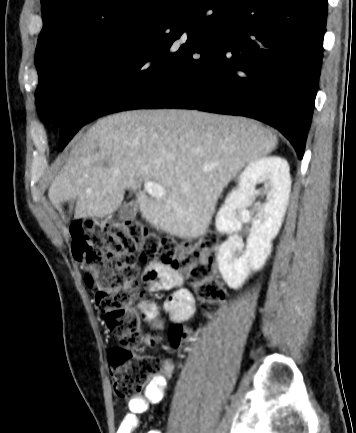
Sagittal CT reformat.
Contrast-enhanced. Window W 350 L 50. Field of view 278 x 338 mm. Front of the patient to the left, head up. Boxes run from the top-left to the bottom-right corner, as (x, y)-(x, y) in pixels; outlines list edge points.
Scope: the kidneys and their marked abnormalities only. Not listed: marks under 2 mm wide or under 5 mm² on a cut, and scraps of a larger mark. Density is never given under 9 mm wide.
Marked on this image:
Right kidney tissue: outline (268, 157) (281, 158) (286, 161) (289, 166) (289, 174) (292, 182) (284, 212) (283, 221) (278, 234) (272, 240) (272, 248) (260, 269) (258, 271) (250, 271) (243, 285) (239, 288) (232, 288) (228, 285) (218, 264) (218, 247) (227, 240) (234, 240) (243, 244) (243, 248) (245, 251) (247, 250) (249, 233) (253, 224) (259, 219) (260, 214) (266, 206) (270, 190) (262, 182) (257, 184) (256, 188) (253, 191) (244, 196) (245, 204) (236, 213) (236, 217) (241, 227) (236, 231) (228, 233) (221, 232) (217, 228) (216, 224) (218, 213) (223, 208) (223, 206) (228, 202) (231, 192) (240, 179) (240, 174) (251, 164).
The right kidney shows no marked abnormality here.